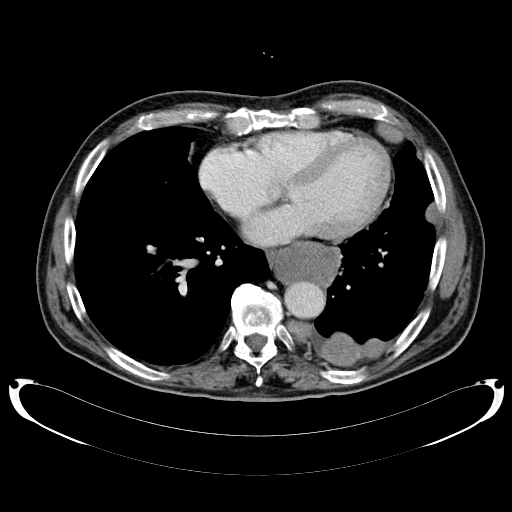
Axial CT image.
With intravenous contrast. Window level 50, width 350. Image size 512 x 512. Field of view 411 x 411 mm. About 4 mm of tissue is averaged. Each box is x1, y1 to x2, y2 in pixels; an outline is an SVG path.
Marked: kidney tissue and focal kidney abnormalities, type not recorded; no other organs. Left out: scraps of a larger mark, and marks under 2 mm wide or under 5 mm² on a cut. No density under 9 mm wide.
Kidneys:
This slice is about 9 cm above the level of the kidneys and shows no kidney.